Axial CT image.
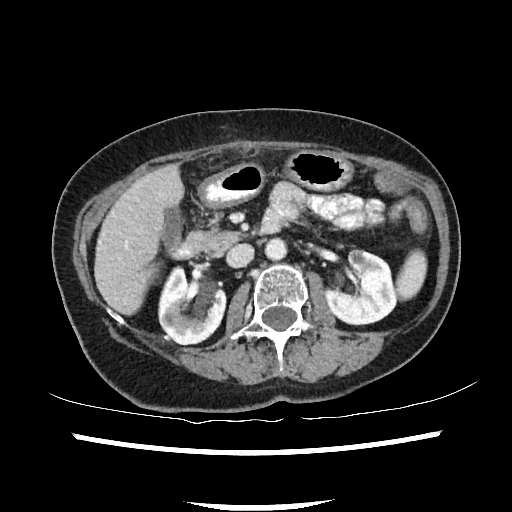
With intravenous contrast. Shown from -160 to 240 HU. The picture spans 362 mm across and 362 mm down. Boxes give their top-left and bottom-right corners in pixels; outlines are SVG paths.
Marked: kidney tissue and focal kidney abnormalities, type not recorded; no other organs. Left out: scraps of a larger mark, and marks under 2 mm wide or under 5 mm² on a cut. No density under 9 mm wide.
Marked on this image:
Right kidney tissue: x1=158 y1=265 x2=229 y2=347. Left kidney x1=325 y1=249 x2=398 y2=327, cut through its interpolar region.
Lesion of the right kidney, lateral part, 11 mm, at x1=162 y1=312 x2=178 y2=327; about 55 HU inside, lower than the kidney tissue beside it (about 130 HU). Lesion of the left kidney, anterior part, 9 mm, at x1=351 y1=251 x2=364 y2=264.
Impression: two marked lesions on this image.